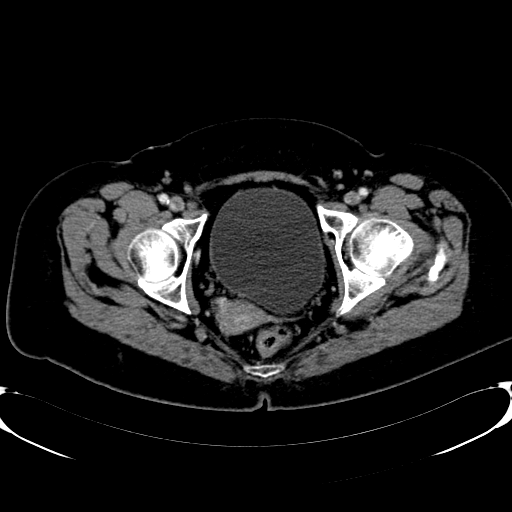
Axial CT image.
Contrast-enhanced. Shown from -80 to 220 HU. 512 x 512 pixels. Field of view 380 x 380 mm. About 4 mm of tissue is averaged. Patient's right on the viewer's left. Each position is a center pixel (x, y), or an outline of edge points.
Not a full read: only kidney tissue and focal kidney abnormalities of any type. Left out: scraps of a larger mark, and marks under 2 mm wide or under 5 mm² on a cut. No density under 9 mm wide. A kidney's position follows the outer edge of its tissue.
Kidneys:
This slice is about 15 cm below the level of the kidney and shows no kidney.